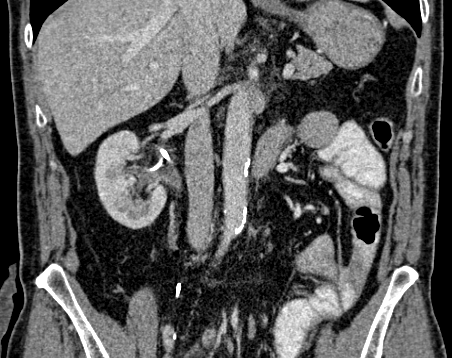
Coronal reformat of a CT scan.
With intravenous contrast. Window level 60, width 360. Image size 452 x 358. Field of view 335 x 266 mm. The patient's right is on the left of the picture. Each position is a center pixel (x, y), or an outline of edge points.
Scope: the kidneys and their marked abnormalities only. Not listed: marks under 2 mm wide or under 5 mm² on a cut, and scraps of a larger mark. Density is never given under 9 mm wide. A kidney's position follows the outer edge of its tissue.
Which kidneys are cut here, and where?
Right kidney tissue: outline (121, 130) (132, 130) (137, 135) (138, 138) (137, 146) (130, 155) (130, 159) (125, 164) (125, 176) (133, 180) (133, 187) (130, 191) (130, 193) (133, 198) (135, 200) (138, 198) (145, 200) (156, 188) (164, 189) (167, 194) (164, 207) (159, 216) (149, 227) (142, 229) (128, 228) (113, 219) (108, 214) (99, 197) (97, 183) (95, 181) (95, 164) (97, 162) (97, 156) (101, 144) (110, 135) (118, 133). The left kidney is absent.
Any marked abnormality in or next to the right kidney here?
No. No focal abnormality is recorded in the right kidney on this cut.
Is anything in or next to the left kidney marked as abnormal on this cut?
No.